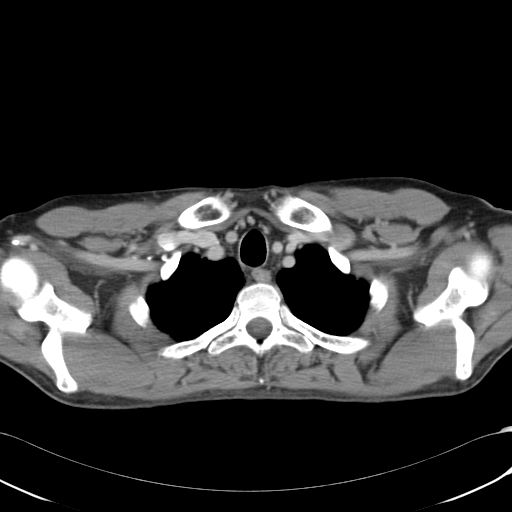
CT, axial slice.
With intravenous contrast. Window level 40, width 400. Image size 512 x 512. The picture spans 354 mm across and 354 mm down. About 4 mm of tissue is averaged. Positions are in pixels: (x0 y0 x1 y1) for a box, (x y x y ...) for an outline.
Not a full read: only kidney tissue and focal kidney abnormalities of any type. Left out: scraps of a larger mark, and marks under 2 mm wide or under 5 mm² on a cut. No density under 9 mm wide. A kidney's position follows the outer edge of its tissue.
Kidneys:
No kidney is on this slice, which lies about 28 cm above the level of the kidneys.